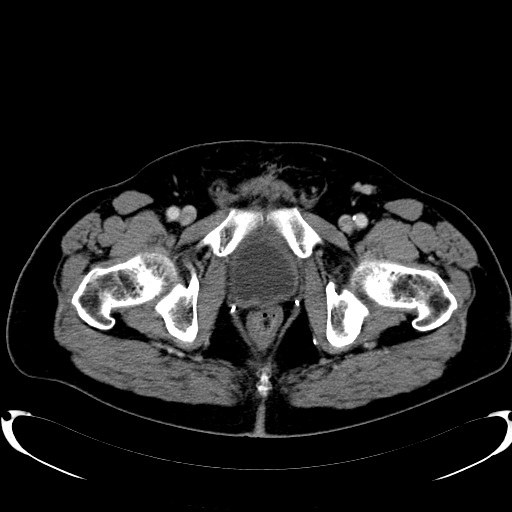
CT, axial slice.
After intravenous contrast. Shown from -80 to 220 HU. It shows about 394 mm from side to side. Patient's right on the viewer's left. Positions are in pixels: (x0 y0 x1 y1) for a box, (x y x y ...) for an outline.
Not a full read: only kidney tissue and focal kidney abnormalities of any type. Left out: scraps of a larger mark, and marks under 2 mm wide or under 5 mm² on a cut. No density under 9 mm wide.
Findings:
The slice lies below the level of the kidneys, by about 19 cm; no kidney tissue is cut.